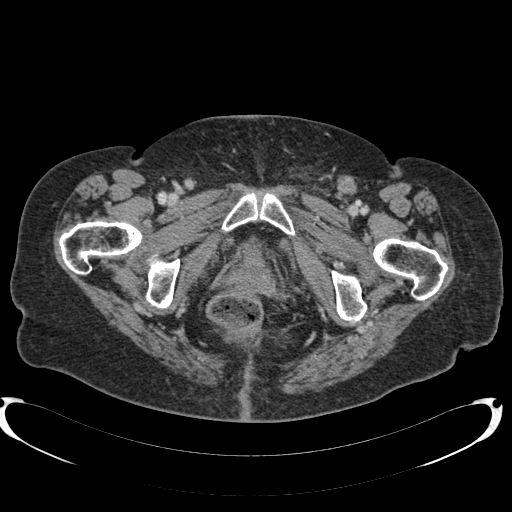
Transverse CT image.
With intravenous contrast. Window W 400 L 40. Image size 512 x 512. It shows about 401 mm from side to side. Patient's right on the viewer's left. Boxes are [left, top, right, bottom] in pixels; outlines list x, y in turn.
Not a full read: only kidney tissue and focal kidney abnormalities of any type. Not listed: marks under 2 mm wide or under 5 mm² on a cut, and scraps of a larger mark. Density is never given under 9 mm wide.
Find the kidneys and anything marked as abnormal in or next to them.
This slice is roughly 16 cm below the level of the kidneys and shows no kidney.